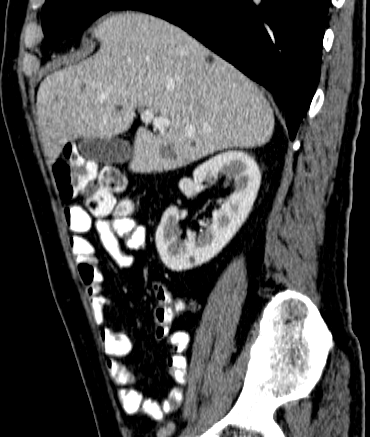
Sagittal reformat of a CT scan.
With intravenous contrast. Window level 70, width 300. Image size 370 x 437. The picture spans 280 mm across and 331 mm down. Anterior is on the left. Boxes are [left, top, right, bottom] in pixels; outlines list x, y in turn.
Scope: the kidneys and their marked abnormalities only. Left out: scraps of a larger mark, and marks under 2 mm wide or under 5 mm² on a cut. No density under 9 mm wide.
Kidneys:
Right kidney tissue: [153, 148, 263, 273].
- Abnormality of the right kidney, lower pole, 6 by 4 mm, at [188, 256, 196, 265].